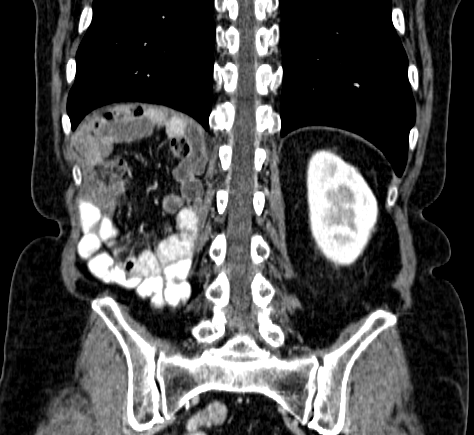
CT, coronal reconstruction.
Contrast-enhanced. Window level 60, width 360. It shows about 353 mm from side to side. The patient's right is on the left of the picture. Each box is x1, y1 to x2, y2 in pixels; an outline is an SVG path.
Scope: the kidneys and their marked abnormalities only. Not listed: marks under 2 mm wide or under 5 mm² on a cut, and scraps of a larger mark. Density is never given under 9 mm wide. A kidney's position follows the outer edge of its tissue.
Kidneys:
No right kidney on this image. The left renal parenchyma is at x1=306 y1=147 x2=380 y2=266.
No lesion is recorded in the left kidney on this cut.